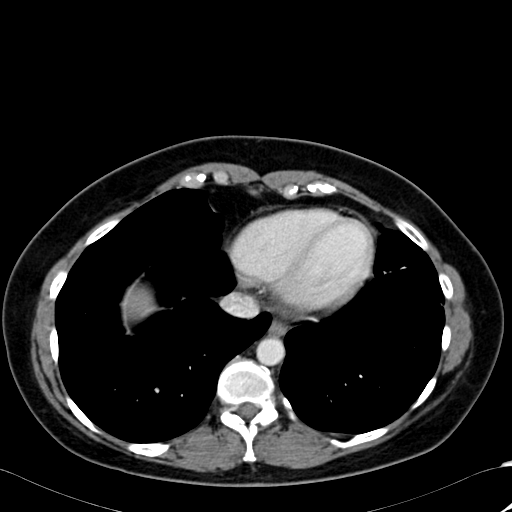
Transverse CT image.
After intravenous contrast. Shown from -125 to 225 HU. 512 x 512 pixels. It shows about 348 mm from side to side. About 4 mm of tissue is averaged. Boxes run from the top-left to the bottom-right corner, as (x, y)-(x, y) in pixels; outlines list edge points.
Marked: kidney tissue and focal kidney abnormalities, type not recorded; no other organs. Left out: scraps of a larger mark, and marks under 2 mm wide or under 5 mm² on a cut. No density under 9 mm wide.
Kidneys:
This slice is about 4 cm above the level of the kidneys and shows no kidney.